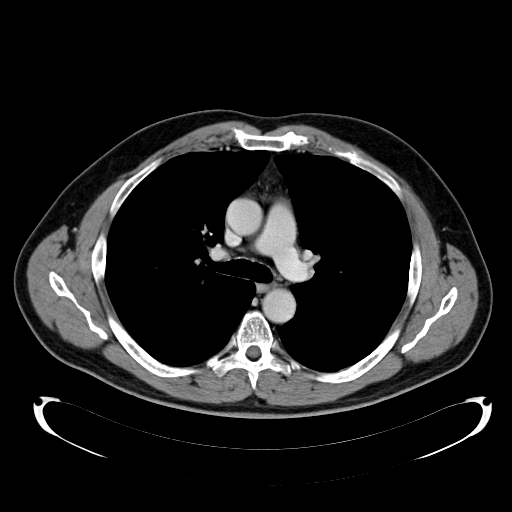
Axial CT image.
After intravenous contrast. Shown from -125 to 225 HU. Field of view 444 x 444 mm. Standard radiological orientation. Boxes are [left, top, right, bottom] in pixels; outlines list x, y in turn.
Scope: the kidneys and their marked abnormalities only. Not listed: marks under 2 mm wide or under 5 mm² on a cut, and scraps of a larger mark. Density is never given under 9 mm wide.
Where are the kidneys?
The slice lies above the level of the kidneys, by roughly 18 cm; no kidney tissue is cut.
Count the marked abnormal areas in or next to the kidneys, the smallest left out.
None.